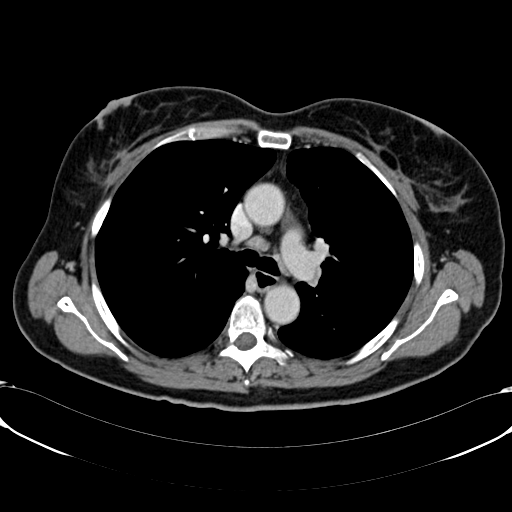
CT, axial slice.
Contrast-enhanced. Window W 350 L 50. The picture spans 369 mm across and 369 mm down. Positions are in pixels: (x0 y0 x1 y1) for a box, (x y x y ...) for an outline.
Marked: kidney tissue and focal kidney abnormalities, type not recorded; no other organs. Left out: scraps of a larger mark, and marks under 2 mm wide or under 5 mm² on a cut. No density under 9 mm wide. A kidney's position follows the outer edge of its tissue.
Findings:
This slice is roughly 16 cm above the level of the kidneys and shows no kidney.